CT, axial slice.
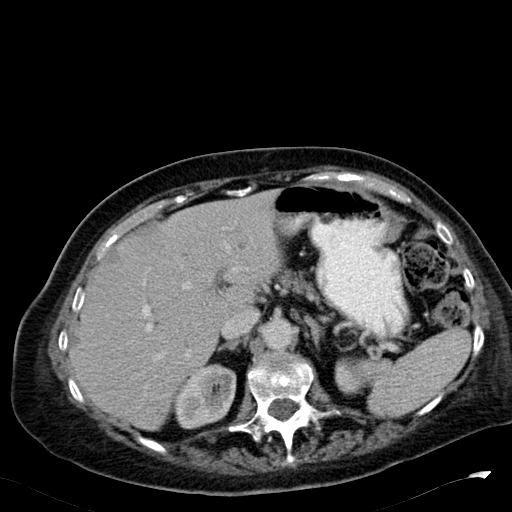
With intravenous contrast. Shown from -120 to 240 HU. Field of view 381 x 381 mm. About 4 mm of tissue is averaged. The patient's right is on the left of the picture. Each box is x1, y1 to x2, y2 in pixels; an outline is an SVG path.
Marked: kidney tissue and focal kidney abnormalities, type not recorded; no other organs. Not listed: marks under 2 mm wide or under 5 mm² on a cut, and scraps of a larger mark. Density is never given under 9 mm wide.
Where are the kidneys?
Right kidney tissue: outline M209 365H219L235 373L236 391L234 401L226 416L219 421L202 425L194 429L183 428L179 425L177 417L174 413L177 396L181 388L194 375L201 369Z, cut through its upper third. Left kidney tissue: outline M338 361H345L355 368L359 373L361 378L360 387L355 391L346 392L338 386L336 379V363Z; the slice crosses its upper third.
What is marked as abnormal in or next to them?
No abnormality is recorded in either kidney on this cut.